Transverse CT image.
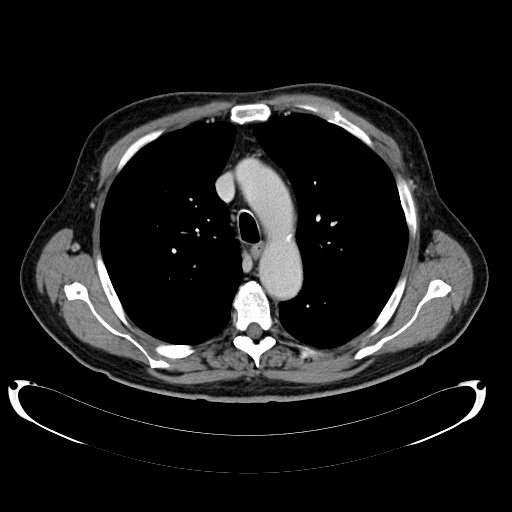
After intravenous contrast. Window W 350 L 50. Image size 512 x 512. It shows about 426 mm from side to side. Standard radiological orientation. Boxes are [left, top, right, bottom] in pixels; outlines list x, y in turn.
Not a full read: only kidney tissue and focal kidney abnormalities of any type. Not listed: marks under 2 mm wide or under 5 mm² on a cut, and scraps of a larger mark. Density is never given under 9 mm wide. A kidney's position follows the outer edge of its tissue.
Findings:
This slice is about 19 cm above the level of the kidneys and shows no kidney.